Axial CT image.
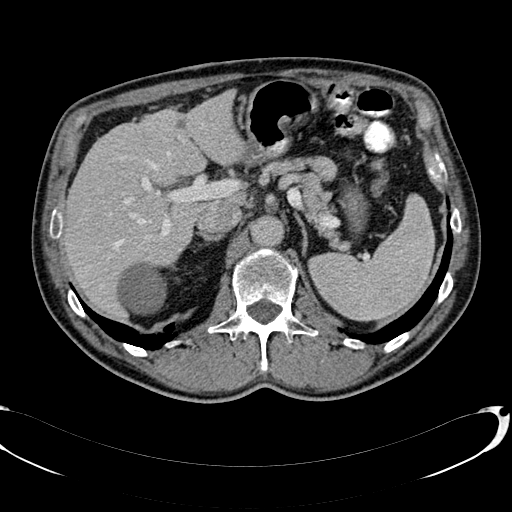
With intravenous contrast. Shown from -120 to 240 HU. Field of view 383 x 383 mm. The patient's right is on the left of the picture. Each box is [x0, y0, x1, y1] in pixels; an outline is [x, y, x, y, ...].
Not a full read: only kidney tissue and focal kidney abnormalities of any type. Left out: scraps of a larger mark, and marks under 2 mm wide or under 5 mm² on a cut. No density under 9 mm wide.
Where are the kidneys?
On the right, this cut meets only the focal abnormality; it joins the kidney tissue on other slices. The left kidney is not seen on this cut.
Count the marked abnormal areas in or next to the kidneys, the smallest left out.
One.
- Focal abnormality of the right kidney, 42 by 38 mm, outline [140, 262, 146, 262, 153, 266, 158, 265, 159, 274, 166, 284, 165, 298, 163, 304, 156, 311, 148, 314, 137, 314, 129, 310, 124, 310, 118, 301, 117, 295, 118, 281, 122, 275, 122, 272, 126, 270, 128, 267, 138, 264]; average density 40 HU.